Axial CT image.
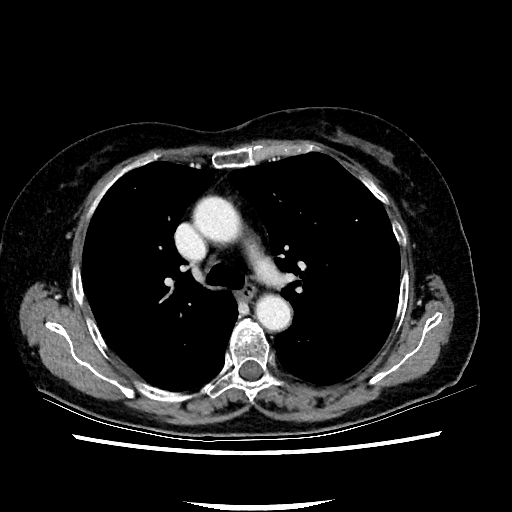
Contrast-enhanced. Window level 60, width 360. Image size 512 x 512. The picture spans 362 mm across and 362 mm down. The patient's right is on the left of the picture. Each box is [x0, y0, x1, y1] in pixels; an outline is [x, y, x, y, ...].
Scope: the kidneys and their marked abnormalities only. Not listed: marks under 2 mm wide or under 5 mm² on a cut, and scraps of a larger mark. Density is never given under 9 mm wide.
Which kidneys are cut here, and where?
The slice lies above the level of the kidneys, by roughly 17 cm; no kidney tissue is cut.
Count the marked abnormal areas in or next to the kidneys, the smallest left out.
None.